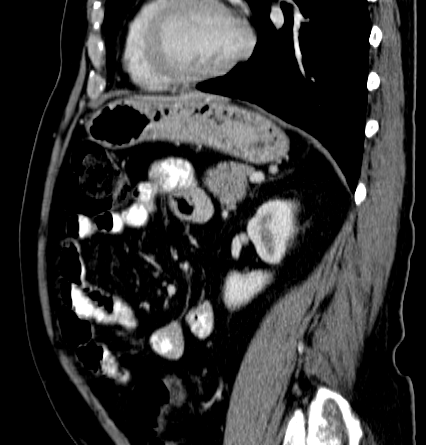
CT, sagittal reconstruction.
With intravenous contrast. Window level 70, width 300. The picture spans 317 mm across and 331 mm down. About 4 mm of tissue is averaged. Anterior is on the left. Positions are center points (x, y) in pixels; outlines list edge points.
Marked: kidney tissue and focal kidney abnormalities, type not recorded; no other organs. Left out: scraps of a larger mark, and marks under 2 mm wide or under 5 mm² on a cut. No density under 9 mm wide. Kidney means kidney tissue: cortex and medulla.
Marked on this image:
Left kidney tissue: in two parts, outline (255, 270) (267, 272) (269, 274) (268, 282) (258, 293) (245, 304) (231, 308) (226, 304) (225, 301) (225, 284) (227, 277) (231, 272) (244, 274) and outline (272, 200) (289, 202) (295, 208) (293, 213) (293, 218) (295, 220) (295, 233) (288, 243) (287, 251) (283, 259) (277, 265) (268, 265) (260, 258) (247, 233) (248, 223) (254, 216) (254, 214) (257, 212) (257, 210) (265, 202).
The left kidney shows no marked abnormality here.